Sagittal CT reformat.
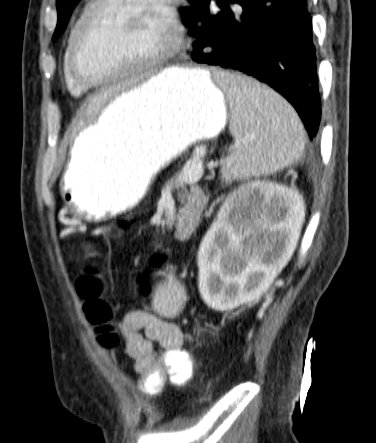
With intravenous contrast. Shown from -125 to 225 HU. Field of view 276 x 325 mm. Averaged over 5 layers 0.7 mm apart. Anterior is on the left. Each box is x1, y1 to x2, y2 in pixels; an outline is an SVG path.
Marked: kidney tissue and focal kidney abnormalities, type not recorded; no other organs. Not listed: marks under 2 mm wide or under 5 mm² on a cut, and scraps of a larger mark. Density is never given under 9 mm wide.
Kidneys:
Left kidney tissue: outline M264 181L277 182L290 186L298 191L303 200L305 210L298 234L299 238L295 245L296 247L292 251L290 259L270 282L269 286L258 296L235 308H212L203 300V297L200 294L201 289L199 250L202 238L219 215L224 203L232 192L249 184Z.
The left kidney shows no marked abnormality here.